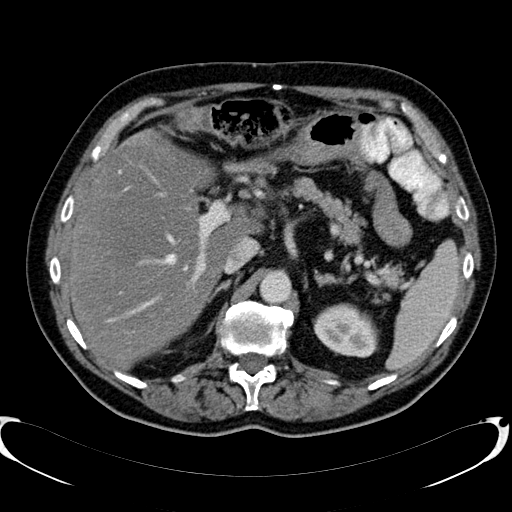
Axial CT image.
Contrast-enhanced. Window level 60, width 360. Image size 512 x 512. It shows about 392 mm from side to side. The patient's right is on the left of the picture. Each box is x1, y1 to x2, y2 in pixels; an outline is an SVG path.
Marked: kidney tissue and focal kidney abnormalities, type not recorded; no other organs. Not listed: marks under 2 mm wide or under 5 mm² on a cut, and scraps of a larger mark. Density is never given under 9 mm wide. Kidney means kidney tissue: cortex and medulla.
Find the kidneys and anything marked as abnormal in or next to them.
This cut lies at the very end of the right kidney. Left kidney tissue: outline M338 304H350L351 306L357 307L361 312L366 313L371 317V320L374 323L377 330V345L374 353L369 355L368 357H354L353 355V356L336 353L335 351L330 350L327 346H325L316 336V317L327 308L337 306Z, cut through its upper pole.
No focal abnormality is recorded in the left kidney on this cut.